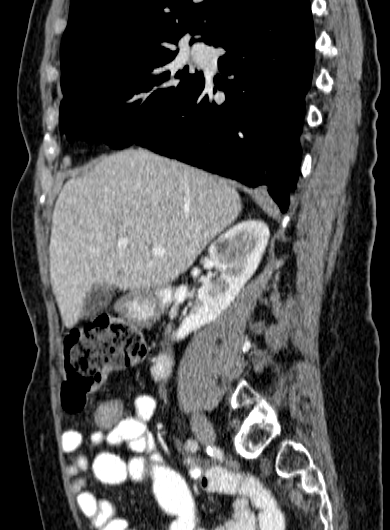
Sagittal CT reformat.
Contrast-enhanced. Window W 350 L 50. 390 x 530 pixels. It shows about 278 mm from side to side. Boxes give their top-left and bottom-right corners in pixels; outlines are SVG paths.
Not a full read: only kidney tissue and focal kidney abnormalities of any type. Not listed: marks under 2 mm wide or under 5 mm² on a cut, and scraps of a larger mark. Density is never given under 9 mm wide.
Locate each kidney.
Right kidney tissue: outline M247 219H261L268 227L269 231L268 244L261 256V260L258 264L257 269L250 277V279L245 283L238 295L234 298V301L229 309L219 318L195 330H192L183 339H177L176 335L181 327L182 320L194 308L198 296V291L201 289L203 283L208 278L218 274L214 273L216 270V265L210 257V247L216 242V245L219 250H226L229 244L227 242H217L219 236H221L224 232L229 231L232 227H235L239 223H242Z.
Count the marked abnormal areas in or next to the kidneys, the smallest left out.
One.
- The right kidney has a focal lesion of 9 mm, anterior upper pole, at x1=215 y1=241 x2=230 y2=251.